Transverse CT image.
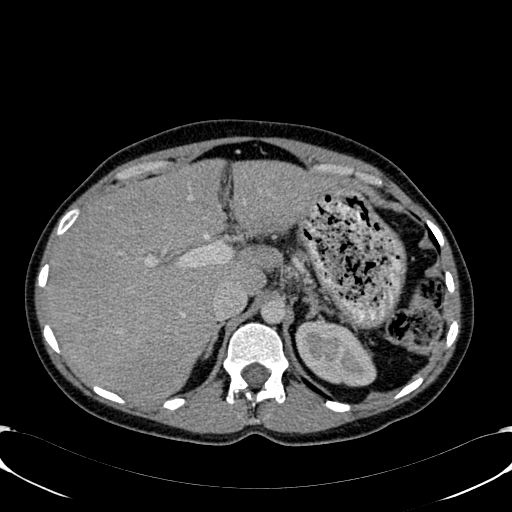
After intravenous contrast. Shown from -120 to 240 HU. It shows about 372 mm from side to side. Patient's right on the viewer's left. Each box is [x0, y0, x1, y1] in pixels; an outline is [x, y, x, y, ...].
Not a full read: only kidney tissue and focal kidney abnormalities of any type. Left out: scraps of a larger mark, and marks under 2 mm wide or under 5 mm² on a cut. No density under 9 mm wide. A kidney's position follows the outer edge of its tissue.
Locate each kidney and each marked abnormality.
No right kidney on this image. Left kidney tissue: [294, 320, 378, 389], cut through its upper pole.
The left kidney shows no marked focal abnormality here.